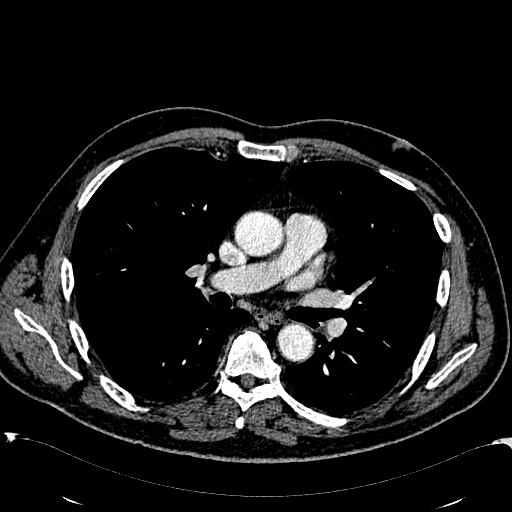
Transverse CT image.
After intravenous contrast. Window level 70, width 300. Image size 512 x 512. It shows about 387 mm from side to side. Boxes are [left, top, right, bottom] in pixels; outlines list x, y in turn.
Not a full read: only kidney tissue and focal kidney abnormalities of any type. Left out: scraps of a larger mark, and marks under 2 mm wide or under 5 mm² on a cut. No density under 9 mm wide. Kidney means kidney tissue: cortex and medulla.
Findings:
This slice is roughly 13 cm above the level of the kidneys and shows no kidney.